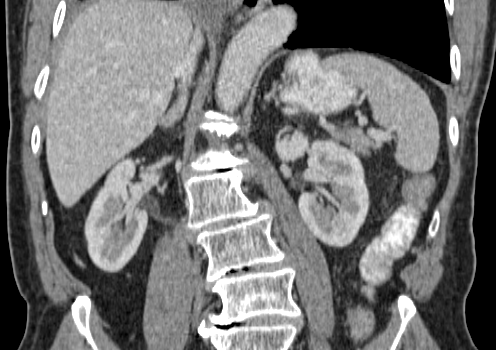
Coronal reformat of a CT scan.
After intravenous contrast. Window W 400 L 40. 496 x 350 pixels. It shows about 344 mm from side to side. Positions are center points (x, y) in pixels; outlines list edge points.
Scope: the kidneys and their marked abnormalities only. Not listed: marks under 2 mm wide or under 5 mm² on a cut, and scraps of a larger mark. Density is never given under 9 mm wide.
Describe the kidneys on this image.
Right kidney tissue: outline (124, 160) (130, 160) (135, 170) (131, 182) (126, 186) (123, 206) (129, 210) (134, 208) (136, 210) (141, 210) (144, 213) (146, 212) (148, 216) (148, 223) (133, 257) (124, 268) (115, 273) (110, 273) (97, 266) (91, 257) (89, 241) (85, 231) (85, 225) (88, 216) (91, 213) (109, 176) (112, 171). Left kidney tissue: in two parts, outline (298, 130) (301, 131) (301, 135) (304, 139) (302, 156) (300, 158) (298, 158) (297, 160) (282, 160) (278, 153) (278, 147) (281, 139) (290, 138) and outline (316, 143) (334, 143) (346, 149) (357, 158) (363, 169) (363, 174) (368, 193) (366, 214) (356, 236) (343, 249) (335, 249) (320, 240) (311, 231) (303, 218) (299, 208) (299, 199) (301, 195) (305, 193) (318, 193) (320, 195) (318, 200) (322, 203) (328, 200) (326, 195) (330, 195) (332, 193) (331, 191) (333, 188) (329, 181) (323, 179) (318, 169) (310, 168) (308, 152).
No abnormality is recorded in either kidney on this cut.